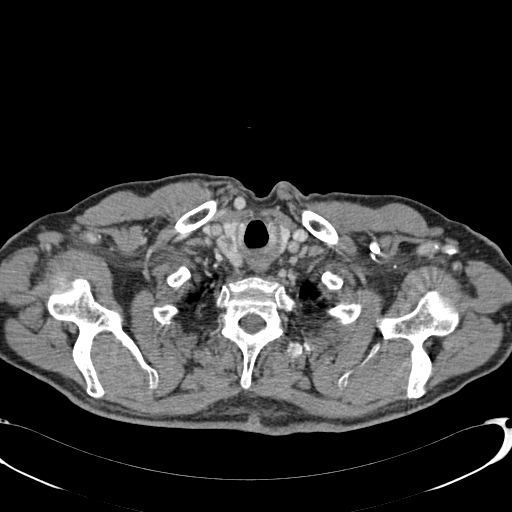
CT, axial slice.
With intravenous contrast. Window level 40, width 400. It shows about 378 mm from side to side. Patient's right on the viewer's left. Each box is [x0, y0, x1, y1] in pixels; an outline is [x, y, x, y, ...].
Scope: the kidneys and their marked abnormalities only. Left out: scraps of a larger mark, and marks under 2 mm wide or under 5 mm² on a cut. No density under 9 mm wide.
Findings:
This slice is about 30 cm above the level of the kidneys and shows no kidney.